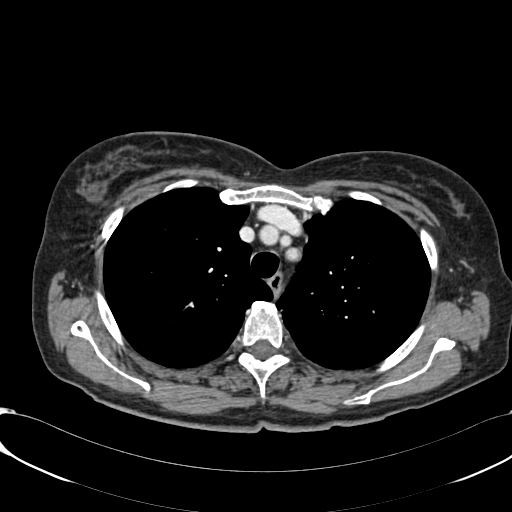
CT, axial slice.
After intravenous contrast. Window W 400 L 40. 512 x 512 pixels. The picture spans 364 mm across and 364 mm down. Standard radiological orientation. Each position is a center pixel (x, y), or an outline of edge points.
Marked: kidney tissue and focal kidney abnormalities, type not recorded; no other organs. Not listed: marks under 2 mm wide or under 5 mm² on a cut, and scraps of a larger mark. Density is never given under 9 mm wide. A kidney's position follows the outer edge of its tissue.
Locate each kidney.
This slice is about 22 cm above the level of the kidneys and shows no kidney.
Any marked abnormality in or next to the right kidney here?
No.
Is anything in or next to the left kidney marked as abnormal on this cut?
No.